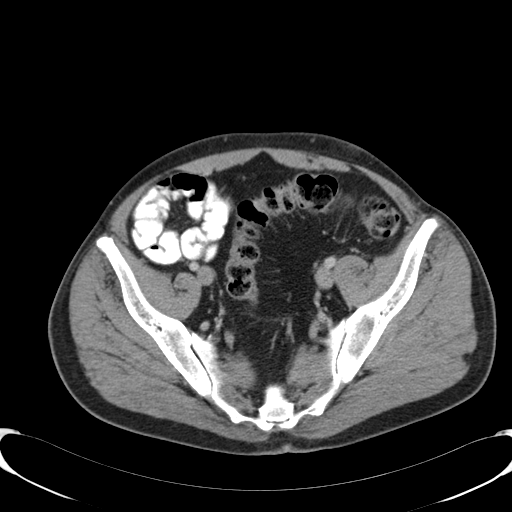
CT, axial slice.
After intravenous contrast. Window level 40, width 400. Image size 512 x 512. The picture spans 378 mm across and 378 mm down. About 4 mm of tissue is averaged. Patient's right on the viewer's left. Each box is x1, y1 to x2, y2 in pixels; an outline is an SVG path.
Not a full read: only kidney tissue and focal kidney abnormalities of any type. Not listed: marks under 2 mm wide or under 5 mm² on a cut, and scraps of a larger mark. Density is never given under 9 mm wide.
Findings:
No kidney is on this slice, which lies roughly 8 cm below the level of the kidney.